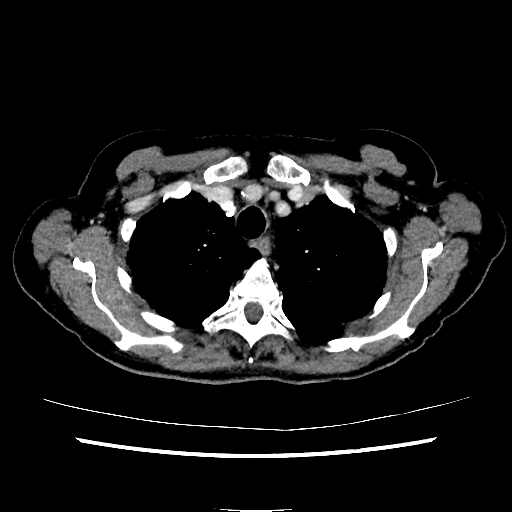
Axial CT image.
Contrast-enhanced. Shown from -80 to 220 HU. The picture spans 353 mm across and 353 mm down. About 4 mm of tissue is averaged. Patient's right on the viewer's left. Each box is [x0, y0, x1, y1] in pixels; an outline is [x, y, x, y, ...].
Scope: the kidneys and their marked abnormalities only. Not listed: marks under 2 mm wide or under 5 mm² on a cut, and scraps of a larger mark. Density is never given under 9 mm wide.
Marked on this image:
This slice is roughly 21 cm above the level of the kidneys and shows no kidney.